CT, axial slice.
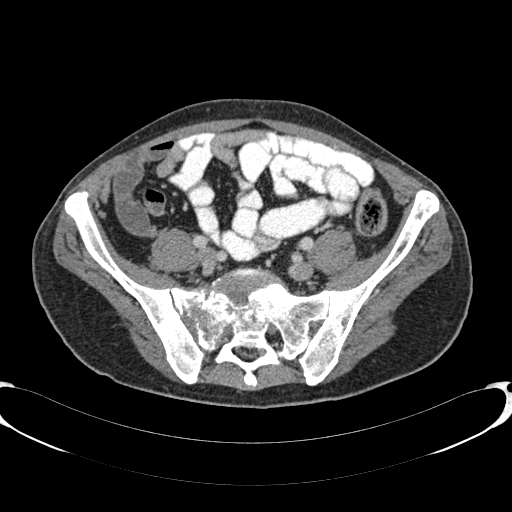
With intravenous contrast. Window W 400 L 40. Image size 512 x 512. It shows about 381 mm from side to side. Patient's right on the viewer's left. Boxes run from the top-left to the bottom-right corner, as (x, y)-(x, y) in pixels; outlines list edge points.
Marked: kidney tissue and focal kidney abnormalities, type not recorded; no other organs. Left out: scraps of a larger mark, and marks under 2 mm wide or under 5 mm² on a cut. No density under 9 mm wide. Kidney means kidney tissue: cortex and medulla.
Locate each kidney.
The slice lies below the level of the kidneys, by about 9 cm; no kidney tissue is cut.
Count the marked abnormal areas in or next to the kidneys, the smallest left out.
None.